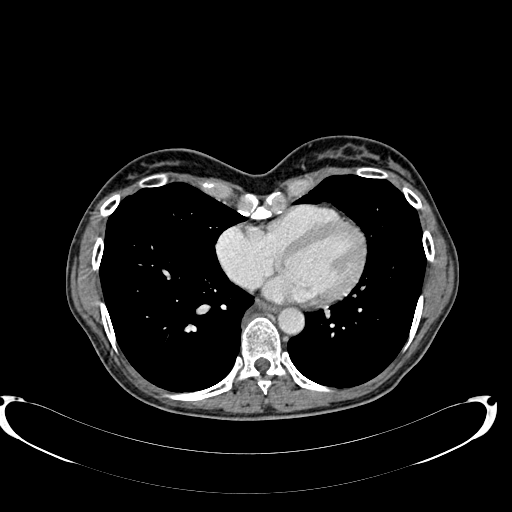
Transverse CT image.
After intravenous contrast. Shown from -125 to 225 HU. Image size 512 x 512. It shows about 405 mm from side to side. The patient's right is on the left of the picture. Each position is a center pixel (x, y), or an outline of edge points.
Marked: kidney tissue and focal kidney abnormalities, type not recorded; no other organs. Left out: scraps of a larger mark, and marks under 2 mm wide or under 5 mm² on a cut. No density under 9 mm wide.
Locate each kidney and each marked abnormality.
No kidney is on this slice, which lies about 9 cm above the level of the kidney.